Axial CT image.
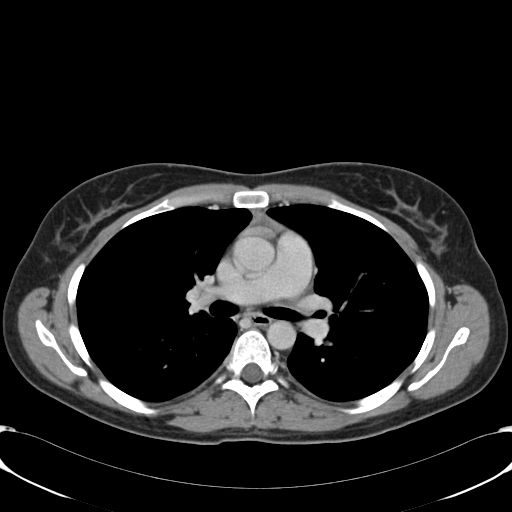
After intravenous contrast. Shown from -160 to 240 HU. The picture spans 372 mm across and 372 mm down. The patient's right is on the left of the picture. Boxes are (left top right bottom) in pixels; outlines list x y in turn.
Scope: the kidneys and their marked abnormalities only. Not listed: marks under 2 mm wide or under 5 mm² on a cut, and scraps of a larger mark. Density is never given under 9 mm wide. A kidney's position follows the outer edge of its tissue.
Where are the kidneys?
No kidney is on this slice, which lies about 12 cm above the level of the kidneys.
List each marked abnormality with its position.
None.